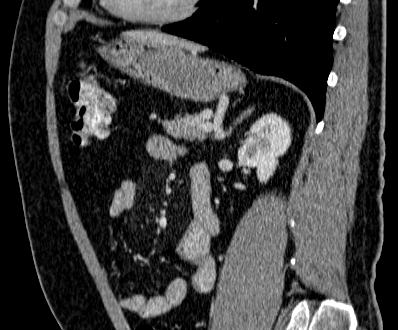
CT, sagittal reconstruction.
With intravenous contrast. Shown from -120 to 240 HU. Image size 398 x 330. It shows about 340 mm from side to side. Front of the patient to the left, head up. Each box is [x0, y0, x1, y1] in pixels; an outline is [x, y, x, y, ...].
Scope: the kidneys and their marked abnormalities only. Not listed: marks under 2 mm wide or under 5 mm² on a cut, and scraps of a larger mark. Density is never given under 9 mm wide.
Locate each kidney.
Left kidney tissue: [236, 110, 292, 181].
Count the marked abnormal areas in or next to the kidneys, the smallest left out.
None.
The left kidney shows no marked lesion here.